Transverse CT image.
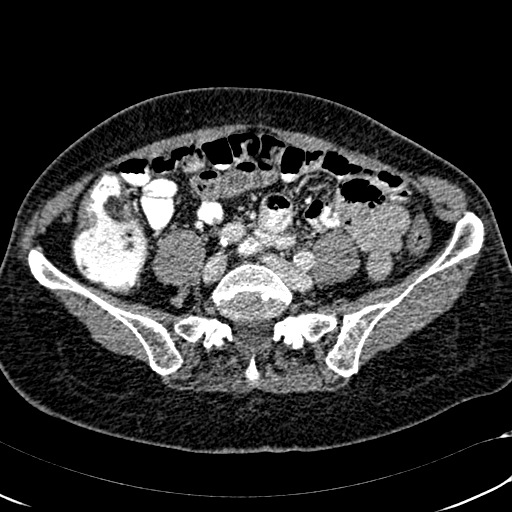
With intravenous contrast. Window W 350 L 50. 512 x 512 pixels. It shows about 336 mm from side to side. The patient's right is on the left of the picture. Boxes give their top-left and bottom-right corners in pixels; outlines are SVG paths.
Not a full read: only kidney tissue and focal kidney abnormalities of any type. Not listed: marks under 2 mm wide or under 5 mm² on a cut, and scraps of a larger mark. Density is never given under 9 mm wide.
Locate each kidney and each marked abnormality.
This slice is roughly 5 cm below the level of the kidneys and shows no kidney.